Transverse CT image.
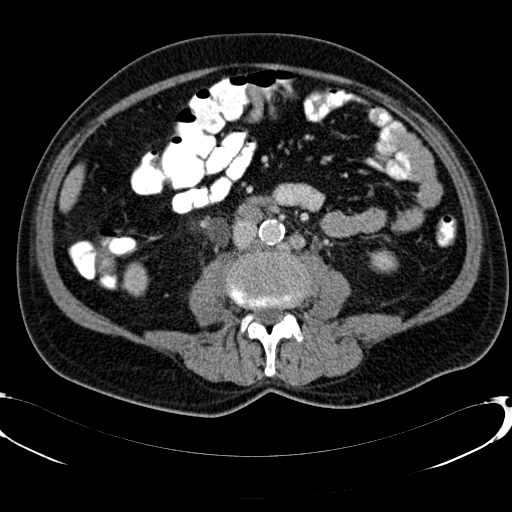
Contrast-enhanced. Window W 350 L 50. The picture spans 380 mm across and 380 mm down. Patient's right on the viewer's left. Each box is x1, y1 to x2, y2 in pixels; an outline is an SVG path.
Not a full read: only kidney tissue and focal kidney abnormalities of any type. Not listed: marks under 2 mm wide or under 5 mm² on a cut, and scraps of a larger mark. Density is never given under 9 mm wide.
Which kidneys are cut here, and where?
Right kidney tissue: outline M133 264H139L146 271L147 275L146 288L143 291L138 292L137 294L135 292L130 291L127 287V285L125 284V275L127 274V271L129 267Z; the slice crosses its lower pole. Left kidney tissue: outline M381 251H387L395 257L396 267L392 269L391 271H379L378 269L373 267L372 253Z, at the level of its lower pole.
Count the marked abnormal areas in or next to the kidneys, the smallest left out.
None.
No focal abnormality is marked in either kidney on this image.